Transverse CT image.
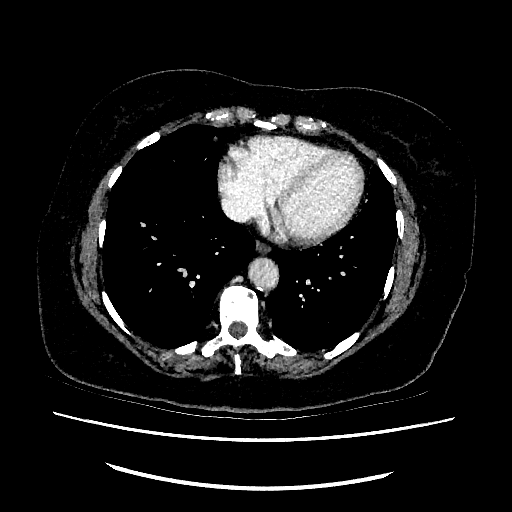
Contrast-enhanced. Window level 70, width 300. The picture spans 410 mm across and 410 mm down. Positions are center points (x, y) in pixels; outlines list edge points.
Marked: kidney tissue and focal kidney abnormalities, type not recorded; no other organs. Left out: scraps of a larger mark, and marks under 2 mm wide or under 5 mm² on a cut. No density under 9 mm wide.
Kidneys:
This slice is about 7 cm above the level of the kidneys and shows no kidney.